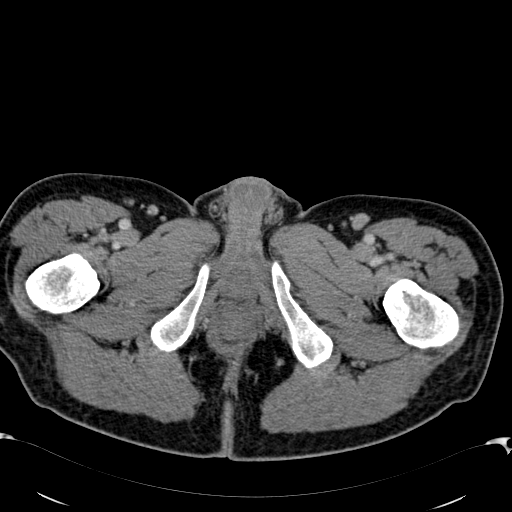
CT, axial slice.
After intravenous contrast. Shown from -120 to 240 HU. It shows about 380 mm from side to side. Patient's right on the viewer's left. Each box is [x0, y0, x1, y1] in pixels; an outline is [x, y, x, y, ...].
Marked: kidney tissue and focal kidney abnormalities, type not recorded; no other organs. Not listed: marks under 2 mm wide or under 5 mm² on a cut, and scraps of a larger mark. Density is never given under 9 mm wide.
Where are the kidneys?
This slice is about 16 cm below the level of the kidneys and shows no kidney.
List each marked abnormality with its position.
None.